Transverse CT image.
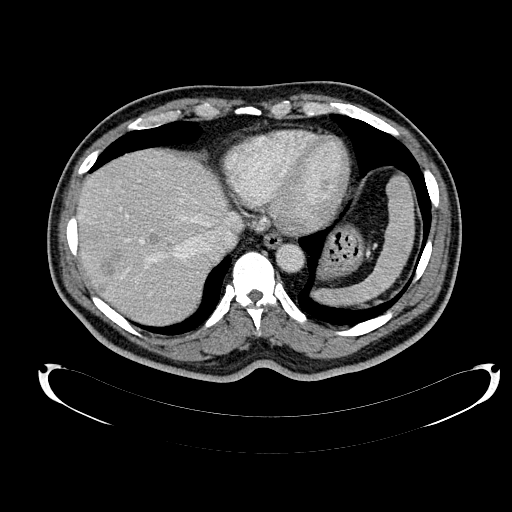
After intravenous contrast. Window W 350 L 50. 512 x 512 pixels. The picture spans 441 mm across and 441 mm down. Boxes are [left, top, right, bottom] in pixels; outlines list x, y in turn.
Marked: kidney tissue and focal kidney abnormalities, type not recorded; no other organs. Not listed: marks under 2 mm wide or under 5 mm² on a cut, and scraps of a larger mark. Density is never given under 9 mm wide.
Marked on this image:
The slice lies above the level of the kidneys, by about 5 cm; no kidney tissue is cut.